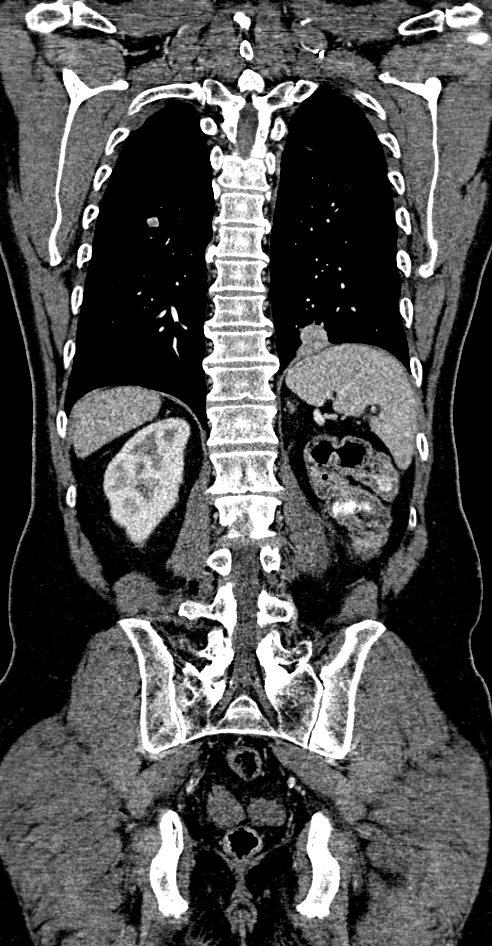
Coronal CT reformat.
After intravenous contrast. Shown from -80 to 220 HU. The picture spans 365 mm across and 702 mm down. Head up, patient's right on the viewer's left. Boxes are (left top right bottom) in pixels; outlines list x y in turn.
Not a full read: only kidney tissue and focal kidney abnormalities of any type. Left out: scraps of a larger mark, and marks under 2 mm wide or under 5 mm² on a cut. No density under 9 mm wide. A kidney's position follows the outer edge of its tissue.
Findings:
Right kidney tissue: outline (171 418 181 419 185 421 190 427 183 454 184 469 182 483 178 486 177 498 173 506 163 516 160 523 146 538 141 540 133 540 130 537 128 530 115 521 111 501 103 489 105 473 109 467 109 463 119 454 128 440 145 427 153 423). The left kidney is not seen on this cut.
The right kidney shows no marked focal abnormality here.